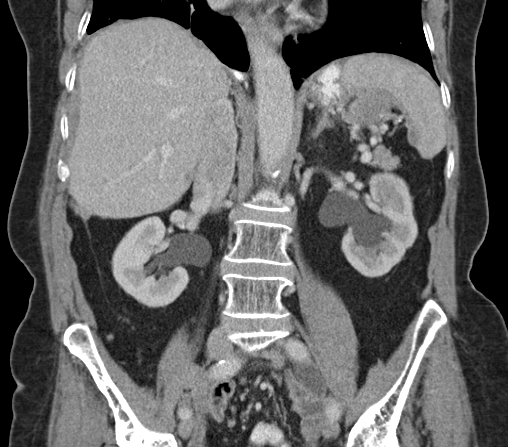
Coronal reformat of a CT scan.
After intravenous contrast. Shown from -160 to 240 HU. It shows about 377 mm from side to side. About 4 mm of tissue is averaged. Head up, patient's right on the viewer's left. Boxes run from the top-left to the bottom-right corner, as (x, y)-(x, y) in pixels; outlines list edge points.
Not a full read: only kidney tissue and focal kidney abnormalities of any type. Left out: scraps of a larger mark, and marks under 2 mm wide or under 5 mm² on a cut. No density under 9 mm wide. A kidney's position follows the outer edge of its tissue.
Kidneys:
The right renal parenchyma is at (110, 214)-(190, 309). Left kidney (340, 172)-(420, 279).
No focal abnormality is marked in either kidney on this image.